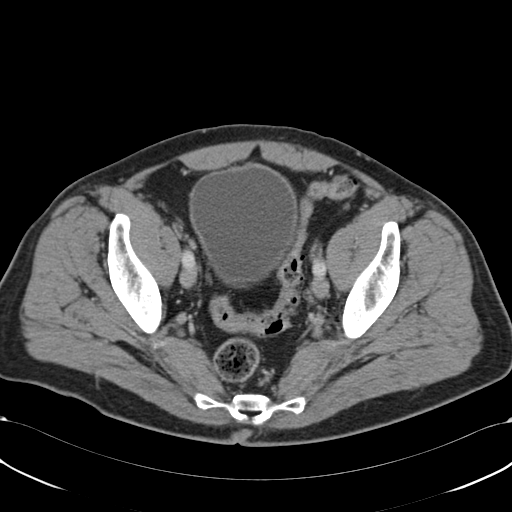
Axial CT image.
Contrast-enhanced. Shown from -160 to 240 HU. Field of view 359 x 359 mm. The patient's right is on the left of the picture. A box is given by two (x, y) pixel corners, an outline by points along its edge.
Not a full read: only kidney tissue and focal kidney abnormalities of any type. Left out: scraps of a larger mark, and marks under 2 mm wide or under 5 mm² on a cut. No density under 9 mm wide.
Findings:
This slice is about 11 cm below the level of the kidneys and shows no kidney.